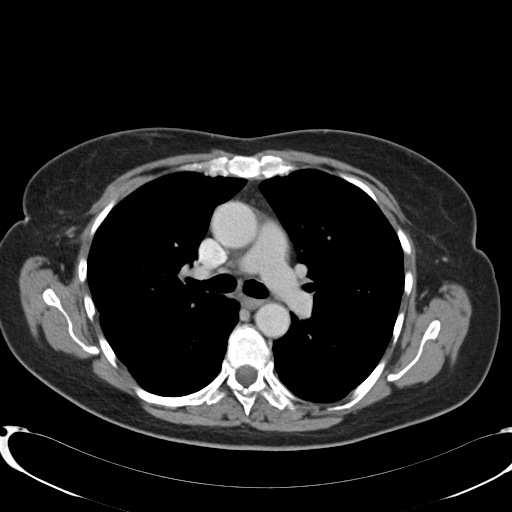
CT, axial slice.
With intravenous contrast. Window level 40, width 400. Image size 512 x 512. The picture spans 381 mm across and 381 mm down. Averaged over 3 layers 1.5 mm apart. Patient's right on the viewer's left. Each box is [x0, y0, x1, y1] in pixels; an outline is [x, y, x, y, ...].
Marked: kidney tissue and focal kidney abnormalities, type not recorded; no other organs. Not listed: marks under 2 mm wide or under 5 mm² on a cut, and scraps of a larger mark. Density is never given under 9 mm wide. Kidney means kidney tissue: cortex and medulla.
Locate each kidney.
No kidney is on this slice, which lies about 15 cm above the level of the kidneys.
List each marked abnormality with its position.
None.